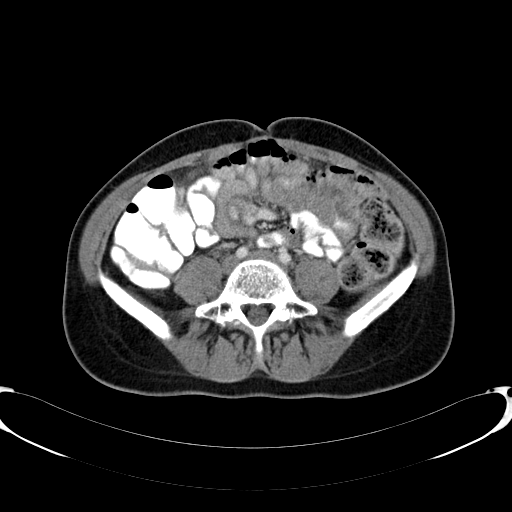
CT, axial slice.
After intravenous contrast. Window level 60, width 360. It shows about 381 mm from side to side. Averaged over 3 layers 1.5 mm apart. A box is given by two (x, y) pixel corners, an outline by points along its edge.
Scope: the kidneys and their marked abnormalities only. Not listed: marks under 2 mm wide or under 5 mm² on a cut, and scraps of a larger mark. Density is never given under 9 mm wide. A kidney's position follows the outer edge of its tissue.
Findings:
This slice is less than 3 cm below the level of the kidneys and shows no kidney.